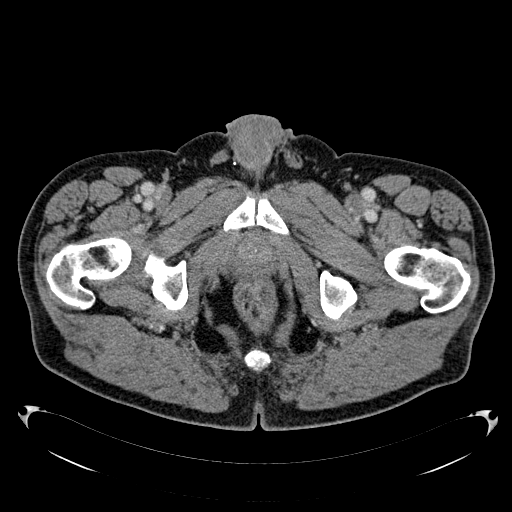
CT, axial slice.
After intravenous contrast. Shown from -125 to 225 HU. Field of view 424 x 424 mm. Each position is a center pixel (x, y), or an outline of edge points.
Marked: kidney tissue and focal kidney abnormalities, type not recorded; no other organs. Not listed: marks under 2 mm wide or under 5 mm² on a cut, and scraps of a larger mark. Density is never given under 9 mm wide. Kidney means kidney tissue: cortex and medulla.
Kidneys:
No kidney is on this slice, which lies about 21 cm below the level of the kidney.